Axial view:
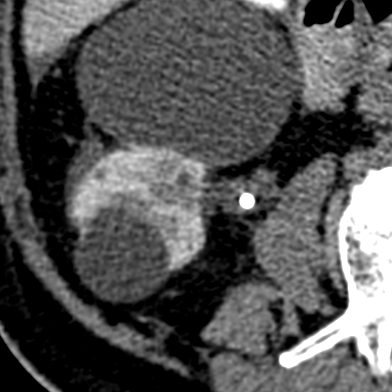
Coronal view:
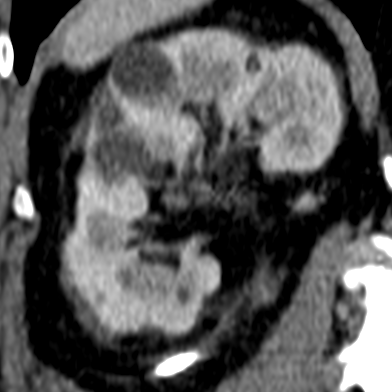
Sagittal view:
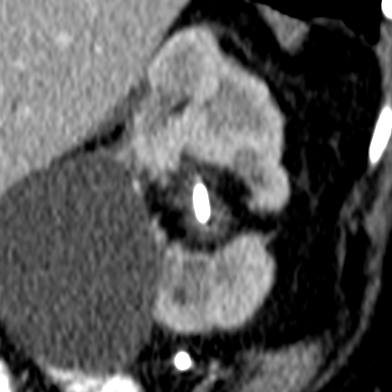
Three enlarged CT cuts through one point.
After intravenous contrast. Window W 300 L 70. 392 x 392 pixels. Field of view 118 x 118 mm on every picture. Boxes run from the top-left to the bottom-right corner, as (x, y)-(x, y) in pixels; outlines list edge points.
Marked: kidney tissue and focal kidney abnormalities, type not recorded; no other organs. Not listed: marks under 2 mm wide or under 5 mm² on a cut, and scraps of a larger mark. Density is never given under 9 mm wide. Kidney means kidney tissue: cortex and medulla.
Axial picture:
Right kidney tissue: outline (111, 137) (117, 140) (125, 140) (129, 143) (154, 143) (158, 146) (166, 146) (173, 151) (196, 157) (203, 163) (211, 163) (213, 165) (209, 171) (209, 188) (206, 191) (206, 199) (203, 204) (203, 242) (197, 254) (186, 265) (176, 269) (170, 275) (166, 274) (166, 247) (153, 229) (132, 214) (116, 206) (111, 206) (99, 212) (92, 219) (86, 231) (78, 233) (75, 228) (75, 219) (72, 216) (72, 198) (75, 195) (72, 190) (72, 181) (76, 180) (96, 157) (103, 155) (104, 143) (107, 143).
Focal abnormality of the right kidney, 18 x 7 mm, outline (84, 140) (97, 140) (100, 143) (102, 143) (103, 144) (103, 156) (97, 157) (89, 165) (89, 168) (77, 180) (74, 180) (72, 182) (72, 190) (67, 191) (64, 188) (64, 183) (66, 181) (66, 176) (69, 172) (69, 164) (72, 161) (72, 158) (75, 155) (75, 152) (80, 147) (81, 143).
Right renal focal abnormality, outline (147, 0) (239, 0) (260, 12) (261, 16) (280, 32) (295, 61) (295, 96) (289, 102) (289, 108) (277, 131) (260, 151) (236, 163) (214, 166) (210, 163) (202, 163) (195, 157) (172, 151) (165, 146) (157, 146) (153, 143) (128, 143) (124, 140) (107, 137) (98, 131) (95, 125) (84, 114) (78, 102) (78, 86) (75, 82) (75, 72) (78, 69) (81, 52) (95, 32) (99, 31) (116, 17) (131, 11); partly outside the picture.
The right kidney has a focal abnormality of 30 x 27 mm, posterior part, outline (110, 206) (117, 206) (139, 217) (155, 230) (166, 246) (166, 276) (163, 285) (148, 297) (143, 297) (139, 300) (110, 300) (107, 297) (101, 297) (86, 287) (86, 284) (75, 268) (75, 241) (78, 235) (89, 227) (92, 218) (98, 212); about 10 HU inside, near water density.
Focal abnormality of the right kidney, at (176, 170)-(193, 188); under 5 mm on this cut.
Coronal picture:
Right kidney tissue: in two parts, outline (91, 111) (95, 113) (96, 117) (96, 134) (92, 144) (92, 158) (109, 180) (126, 180) (147, 171) (155, 170) (157, 172) (149, 204) (134, 233) (136, 240) (144, 248) (144, 262) (149, 265) (172, 269) (180, 262) (176, 256) (185, 246) (192, 246) (199, 254) (208, 256) (217, 266) (218, 276) (209, 294) (209, 299) (195, 321) (181, 335) (165, 335) (156, 331) (141, 331) (123, 336) (110, 335) (97, 318) (84, 309) (85, 303) (78, 298) (79, 291) (75, 282) (75, 276) (64, 259) (63, 246) (69, 223) (75, 215) (78, 173) (83, 165) (84, 118) (86, 113) and outline (191, 27) (241, 27) (261, 42) (283, 43) (297, 40) (313, 47) (320, 54) (332, 75) (338, 81) (343, 97) (346, 116) (343, 130) (335, 149) (320, 164) (309, 171) (289, 172) (276, 170) (268, 164) (264, 152) (264, 142) (271, 134) (273, 129) (261, 117) (254, 118) (248, 131) (239, 133) (219, 121) (213, 102) (206, 97) (200, 96) (186, 104) (194, 117) (195, 134) (189, 148) (184, 153) (183, 159) (163, 171) (157, 171) (156, 167) (160, 159) (156, 155) (152, 144) (144, 139) (143, 131) (140, 128) (127, 125) (123, 119) (120, 105) (113, 101) (107, 93) (97, 91) (96, 87) (111, 73) (118, 94) (129, 101) (159, 101) (164, 97) (170, 96) (173, 93) (173, 88) (178, 83) (179, 78) (164, 54) (163, 49) (155, 38) (169, 36).
Right renal focal abnormality, outline (65, 261) (68, 261) (70, 267) (75, 273) (76, 283) (80, 292) (79, 297) (85, 302) (84, 307) (95, 315) (102, 322) (106, 330) (115, 337) (117, 342) (115, 345) (98, 344) (97, 339) (90, 332) (85, 330) (77, 319) (74, 308) (66, 299) (58, 279) (59, 270); only its edge is cut here.
30 x 18 mm focal abnormality of the right kidney, lateral part, outline (96, 91) (107, 92) (113, 100) (120, 103) (124, 119) (129, 125) (143, 129) (144, 138) (152, 143) (160, 158) (155, 170) (129, 180) (109, 181) (98, 169) (91, 156) (92, 142) (95, 137) (95, 114) (86, 108) (87, 97).
Focal abnormality of the right kidney, 22 x 20 mm, outline (141, 41) (152, 41) (159, 44) (179, 76) (178, 84) (173, 89) (173, 95) (161, 101) (127, 101) (119, 96) (115, 90) (110, 70) (113, 52).
The right kidney has a focal abnormality of 5 x 4 mm, at (176, 284)-(193, 305).
The right kidney has a focal abnormality of 6 x 6 mm, at (242, 50)-(265, 73).
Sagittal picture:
Right kidney tissue: in two parts, outline (206, 22) (226, 28) (220, 40) (220, 48) (246, 62) (262, 78) (282, 113) (283, 144) (280, 149) (280, 158) (288, 172) (290, 184) (288, 198) (275, 215) (257, 216) (252, 214) (250, 184) (246, 181) (238, 180) (221, 162) (215, 159) (192, 159) (195, 156) (206, 156) (207, 153) (179, 152) (158, 177) (147, 194) (143, 193) (141, 187) (134, 184) (131, 170) (115, 159) (128, 143) (128, 134) (134, 124) (148, 88) (148, 83) (144, 79) (167, 38) (181, 27) (196, 27) and outline (150, 224) (165, 231) (183, 250) (190, 252) (197, 251) (203, 255) (210, 255) (231, 241) (250, 232) (264, 233) (273, 279) (258, 312) (237, 324) (217, 330) (178, 331) (162, 323) (152, 326) (151, 313) (160, 277) (160, 253) (158, 247) (161, 243) (148, 229).
Right renal focal abnormality, outline (120, 136) (125, 137) (128, 144) (115, 158) (131, 169) (134, 183) (142, 187) (142, 195) (138, 200) (143, 208) (146, 224) (161, 242) (158, 248) (160, 252) (160, 278) (155, 293) (151, 322) (148, 334) (135, 355) (125, 368) (117, 371) (109, 379) (96, 380) (84, 375) (63, 375) (56, 370) (47, 369) (28, 355) (5, 332) (0, 324) (0, 197) (13, 182) (56, 157) (107, 146); cut off by the picture's edge.
Focal abnormality of the right kidney, 6 x 5 mm, at (171, 284)-(190, 307).
The focal abnormality at (176, 170)-(193, 188) (axial), (176, 284)-(193, 305) (coronal) and (171, 284)-(190, 307) (sagittal) is one and the same: right kidney, under 5 mm on the axial cut.